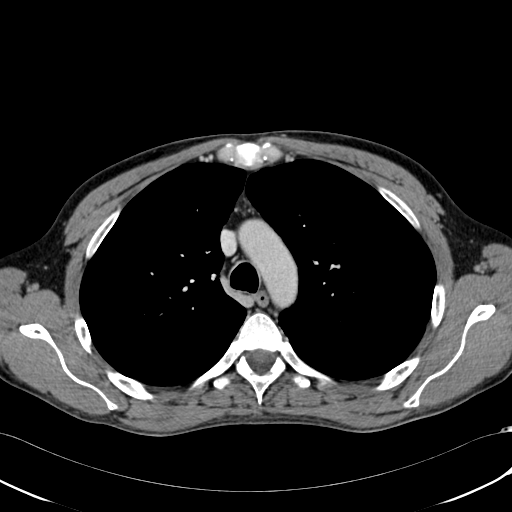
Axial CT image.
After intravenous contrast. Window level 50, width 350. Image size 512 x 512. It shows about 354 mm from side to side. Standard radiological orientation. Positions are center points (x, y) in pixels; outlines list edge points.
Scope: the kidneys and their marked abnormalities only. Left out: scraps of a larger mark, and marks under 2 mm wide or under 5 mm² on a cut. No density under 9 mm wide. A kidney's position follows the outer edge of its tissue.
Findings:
The slice lies above the level of the kidneys, by roughly 22 cm; no kidney tissue is cut.